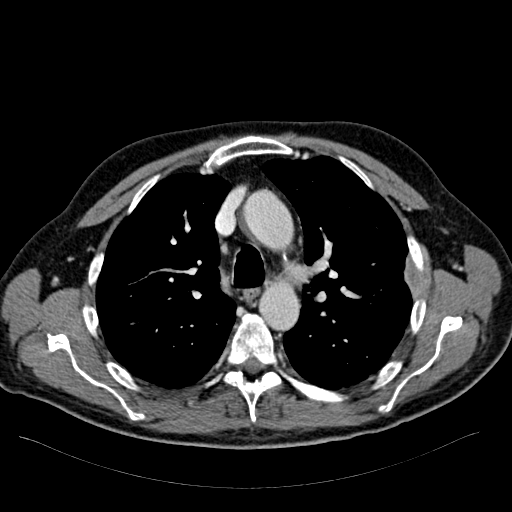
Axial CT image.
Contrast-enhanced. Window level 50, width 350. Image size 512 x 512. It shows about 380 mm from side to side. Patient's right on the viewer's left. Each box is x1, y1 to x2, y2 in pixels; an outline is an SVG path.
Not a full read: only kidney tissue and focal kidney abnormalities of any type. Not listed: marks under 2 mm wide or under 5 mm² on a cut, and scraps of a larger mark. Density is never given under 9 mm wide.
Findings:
This slice is about 19 cm above the level of the kidneys and shows no kidney.